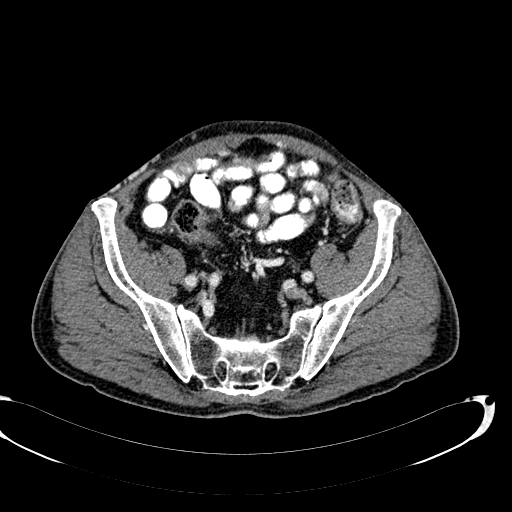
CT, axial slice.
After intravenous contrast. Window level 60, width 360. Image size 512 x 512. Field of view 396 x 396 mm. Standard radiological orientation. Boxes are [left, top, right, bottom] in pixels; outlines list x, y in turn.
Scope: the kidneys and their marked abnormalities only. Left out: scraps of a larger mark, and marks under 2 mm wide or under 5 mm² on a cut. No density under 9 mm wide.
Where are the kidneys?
This slice is about 9 cm below the level of the kidney and shows no kidney.
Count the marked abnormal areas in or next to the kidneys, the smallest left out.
None.